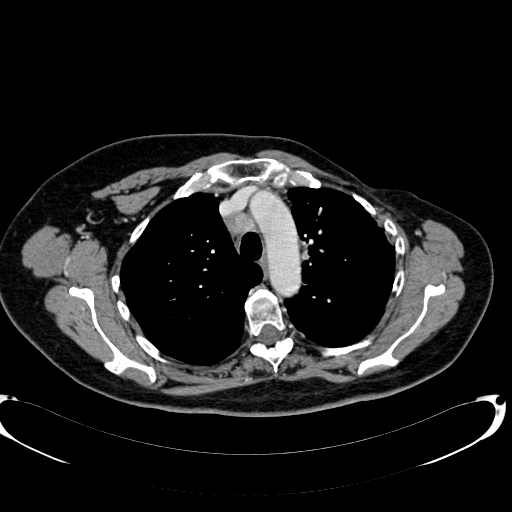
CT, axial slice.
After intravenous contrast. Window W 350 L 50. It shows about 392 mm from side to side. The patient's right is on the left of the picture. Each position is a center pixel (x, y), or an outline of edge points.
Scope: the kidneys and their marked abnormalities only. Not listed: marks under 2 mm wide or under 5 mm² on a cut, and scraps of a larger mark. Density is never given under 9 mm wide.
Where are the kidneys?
This slice is about 20 cm above the level of the kidneys and shows no kidney.
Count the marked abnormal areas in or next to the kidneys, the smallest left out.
None.